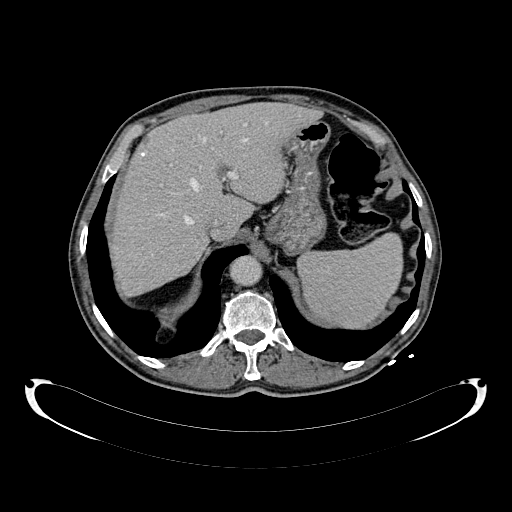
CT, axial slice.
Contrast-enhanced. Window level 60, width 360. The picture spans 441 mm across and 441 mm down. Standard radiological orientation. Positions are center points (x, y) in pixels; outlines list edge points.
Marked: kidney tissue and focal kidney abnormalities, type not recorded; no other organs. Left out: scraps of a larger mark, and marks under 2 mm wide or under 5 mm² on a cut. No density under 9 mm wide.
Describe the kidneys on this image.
This slice is less than 3 cm above the level of the kidneys and shows no kidney.